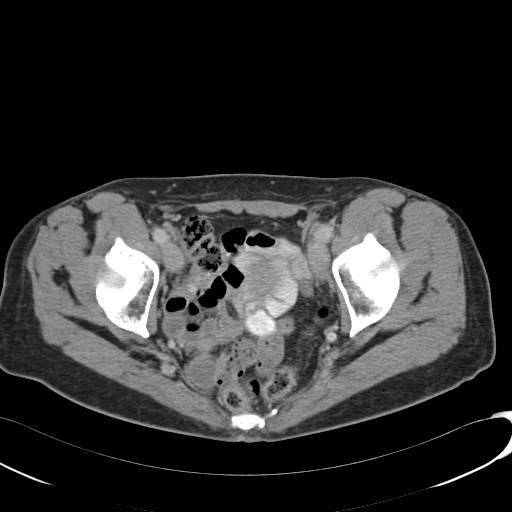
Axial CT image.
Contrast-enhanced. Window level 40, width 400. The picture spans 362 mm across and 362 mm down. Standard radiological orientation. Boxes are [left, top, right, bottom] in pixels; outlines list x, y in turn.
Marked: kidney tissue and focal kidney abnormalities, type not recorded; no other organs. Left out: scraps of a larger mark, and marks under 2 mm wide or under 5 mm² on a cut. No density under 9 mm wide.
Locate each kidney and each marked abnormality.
No kidney is on this slice, which lies about 17 cm below the level of the kidneys.